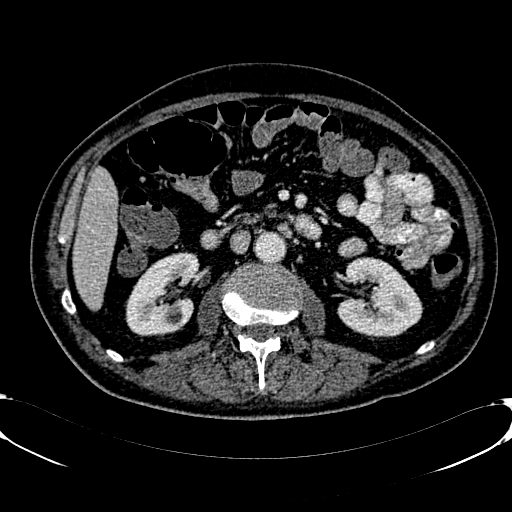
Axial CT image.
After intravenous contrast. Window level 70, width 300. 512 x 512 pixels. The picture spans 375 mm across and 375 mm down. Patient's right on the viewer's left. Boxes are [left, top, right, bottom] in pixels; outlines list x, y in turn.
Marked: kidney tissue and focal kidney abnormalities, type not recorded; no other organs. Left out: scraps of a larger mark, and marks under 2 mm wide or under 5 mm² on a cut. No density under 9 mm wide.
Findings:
Right kidney tissue: outline [179, 253, 188, 253, 195, 255, 199, 260, 198, 270, 194, 277, 192, 278, 183, 279, 181, 277, 179, 277, 171, 281, 165, 289, 164, 296, 160, 297, 157, 303, 161, 306, 163, 304, 172, 304, 180, 298, 192, 299, 193, 309, 188, 322, 177, 331, 167, 335, 143, 336, 135, 334, 129, 328, 126, 320, 127, 303, 131, 291, 143, 273, 154, 263, 168, 256], at the level of its interpolar region. Left kidney tissue: outline [363, 257, 376, 258, 389, 264, 411, 285, 416, 292, 423, 309, 423, 314, 420, 320, 414, 326, 402, 333, 392, 336, 365, 335, 351, 329, 345, 325, 339, 318, 337, 312, 338, 306, 346, 299, 359, 299, 372, 308, 373, 308, 376, 305, 376, 302, 379, 299, 377, 285, 369, 280, 349, 282, 346, 277, 347, 265, 355, 259], cut through its interpolar region.
- 1.4 x 1.2 cm abnormality of the right kidney, posteromedial part, at [165, 304, 184, 325]; average density 20 HU, darker than the nearby kidney tissue (about 135 HU).
No abnormality is recorded in the left kidney on this cut.